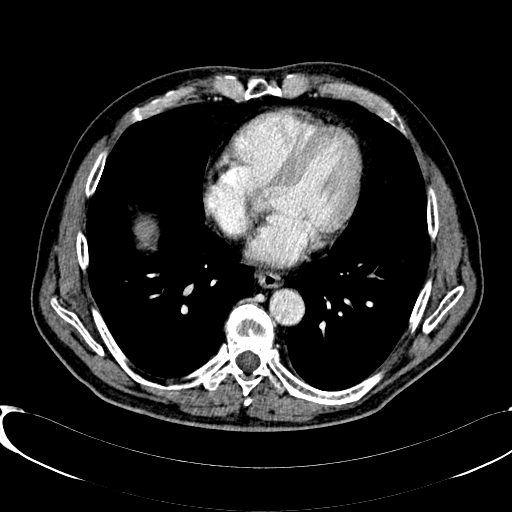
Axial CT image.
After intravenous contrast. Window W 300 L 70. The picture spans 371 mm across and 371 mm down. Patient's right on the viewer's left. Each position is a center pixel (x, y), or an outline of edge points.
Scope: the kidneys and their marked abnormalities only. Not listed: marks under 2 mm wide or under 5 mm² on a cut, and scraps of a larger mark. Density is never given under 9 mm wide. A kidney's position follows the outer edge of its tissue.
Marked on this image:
This slice is about 10 cm above the level of the kidneys and shows no kidney.